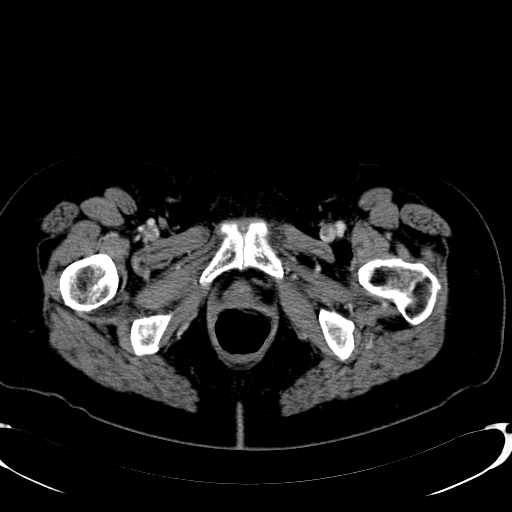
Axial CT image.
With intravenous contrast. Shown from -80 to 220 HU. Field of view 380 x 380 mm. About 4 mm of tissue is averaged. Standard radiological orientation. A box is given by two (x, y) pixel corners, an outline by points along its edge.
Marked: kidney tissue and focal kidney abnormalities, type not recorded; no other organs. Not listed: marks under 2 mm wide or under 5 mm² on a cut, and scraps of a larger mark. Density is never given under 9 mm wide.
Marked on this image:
The slice lies below the level of the kidneys, by about 19 cm; no kidney tissue is cut.